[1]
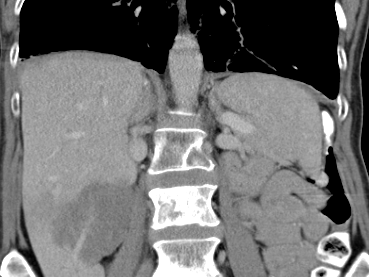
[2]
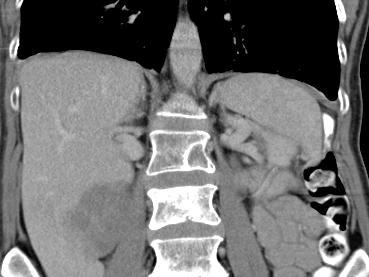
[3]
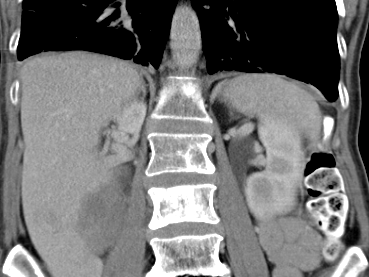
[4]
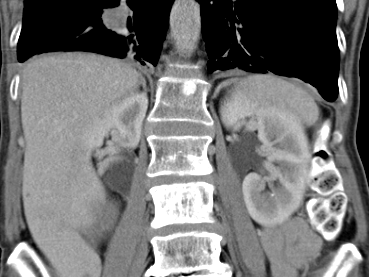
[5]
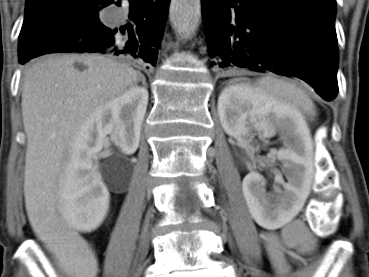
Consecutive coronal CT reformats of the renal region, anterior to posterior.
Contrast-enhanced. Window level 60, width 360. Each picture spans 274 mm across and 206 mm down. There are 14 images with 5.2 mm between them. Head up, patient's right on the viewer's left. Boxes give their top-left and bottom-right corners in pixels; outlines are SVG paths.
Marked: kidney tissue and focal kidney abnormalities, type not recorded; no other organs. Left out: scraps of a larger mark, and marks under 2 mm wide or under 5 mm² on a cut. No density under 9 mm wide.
The left kidney comes into view on image 2. The right kidney comes into view on image 3.
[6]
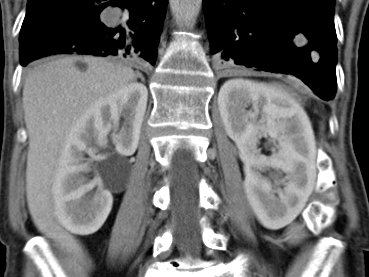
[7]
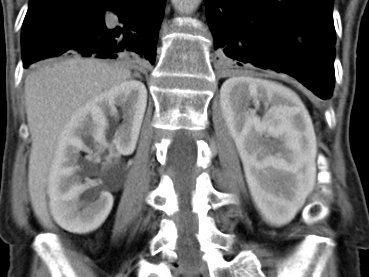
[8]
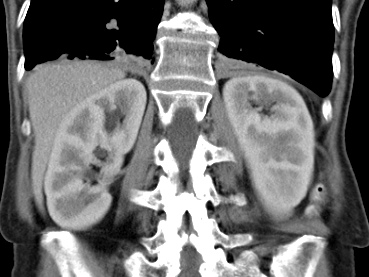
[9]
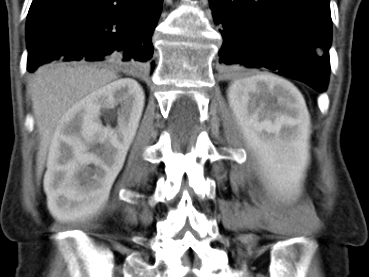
On image 8, right kidney x1=42 y1=77 x2=149 y2=231 and left kidney x1=221 y1=74 x2=317 y2=219. The right kidney has an abnormality of 7 mm, lateral mid portion, on image 7 at x1=82 y1=136 x2=93 y2=143. A further abnormality on the right goes on past image 9.
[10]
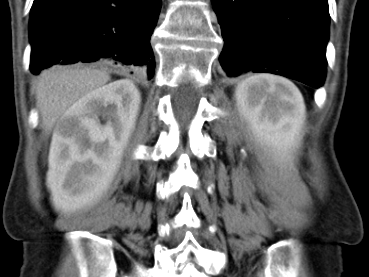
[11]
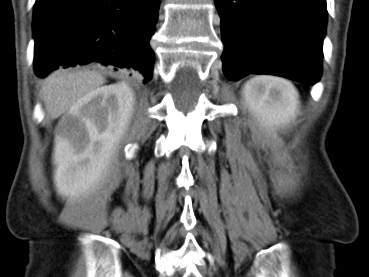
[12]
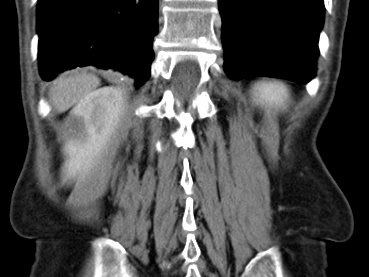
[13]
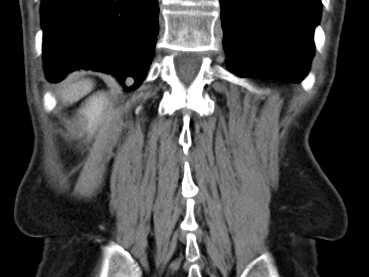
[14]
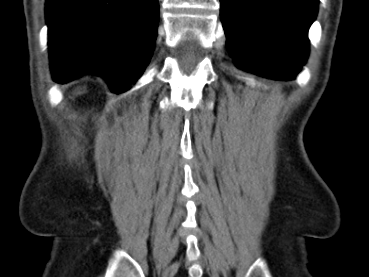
On image 11, right kidney outline M120 82L129 83L134 93L133 113L123 141L102 183L78 201L69 202L58 195L55 186L54 135L56 134L60 138L67 139L79 151L85 148L91 139L88 135V129L84 122L78 116L67 115L68 108L91 91L100 88L104 85H113Z and left kidney x1=239 y1=73 x2=302 y2=138. Abnormality of the right kidney, posterolateral mid portion, 29 mm, seen from image 9 to 13; on image 11 it is at x1=53 y1=114 x2=92 y2=153; about 60 HU inside, hypodense to the adjacent parenchyma (125 HU). Left kidney: last seen on image 12. Right kidney: last seen on image 13.
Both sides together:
The right kidney measures about 12.5 cm from pole to pole (tissue volume about 170 mL), with two marked abnormalities seen on these images.
The left kidney measures about 12 cm from pole to pole (tissue volume about 180 mL), with no marked abnormalities.